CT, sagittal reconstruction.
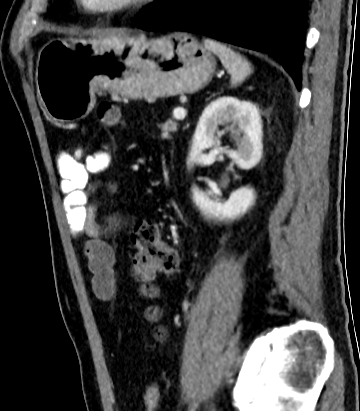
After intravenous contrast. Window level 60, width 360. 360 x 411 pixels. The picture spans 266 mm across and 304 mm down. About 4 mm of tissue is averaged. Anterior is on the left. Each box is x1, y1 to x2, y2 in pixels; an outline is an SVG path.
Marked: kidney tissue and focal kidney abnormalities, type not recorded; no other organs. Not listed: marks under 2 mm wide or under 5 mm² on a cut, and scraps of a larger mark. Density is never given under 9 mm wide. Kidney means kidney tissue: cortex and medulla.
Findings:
Left kidney tissue: in two parts, outline M220 96H234L240 100H248L258 107L262 121V158L258 164L252 169L242 170L225 153L227 149H233L235 147V145L232 140L235 131L232 128L228 129L223 126L220 128L221 136L219 144L215 147L206 149L203 152L200 161L192 170H189L187 167V159L197 123L205 107Z and outline M194 186L198 187L208 197L218 202H225L232 192L240 187L249 186L253 189L255 193V200L249 211L240 218L233 220L231 222H215L211 219H207L196 207L192 200L191 194V189Z.
No focal abnormality is marked in the left kidney on this image.